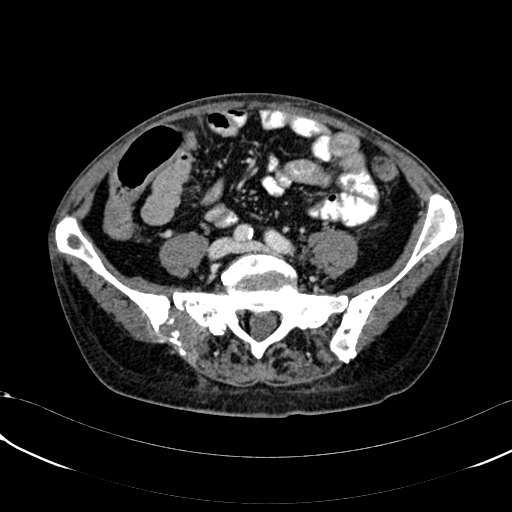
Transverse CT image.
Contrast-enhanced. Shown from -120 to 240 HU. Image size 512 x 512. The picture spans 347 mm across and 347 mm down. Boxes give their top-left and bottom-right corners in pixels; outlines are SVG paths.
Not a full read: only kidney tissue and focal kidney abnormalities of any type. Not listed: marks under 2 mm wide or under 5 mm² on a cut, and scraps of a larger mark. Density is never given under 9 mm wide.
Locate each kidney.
No kidney is on this slice, which lies about 3 cm below the level of the kidneys.
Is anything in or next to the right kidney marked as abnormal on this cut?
No.
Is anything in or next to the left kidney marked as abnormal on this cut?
No.